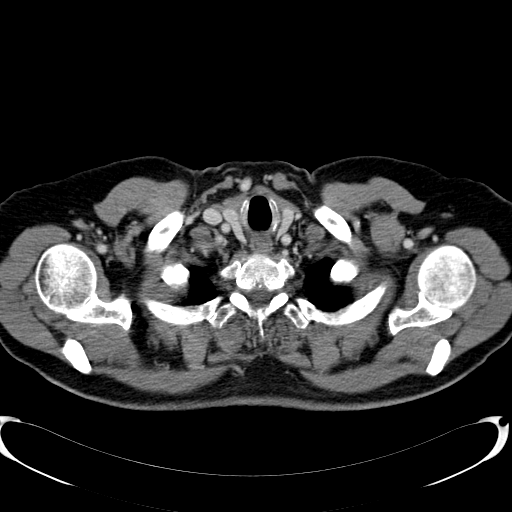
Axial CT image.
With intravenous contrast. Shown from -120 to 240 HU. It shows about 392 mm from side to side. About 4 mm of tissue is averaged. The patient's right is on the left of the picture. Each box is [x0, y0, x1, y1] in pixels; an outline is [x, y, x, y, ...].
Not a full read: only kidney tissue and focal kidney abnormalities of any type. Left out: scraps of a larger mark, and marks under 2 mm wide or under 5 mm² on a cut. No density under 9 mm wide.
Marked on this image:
No kidney is on this slice, which lies about 27 cm above the level of the kidneys.